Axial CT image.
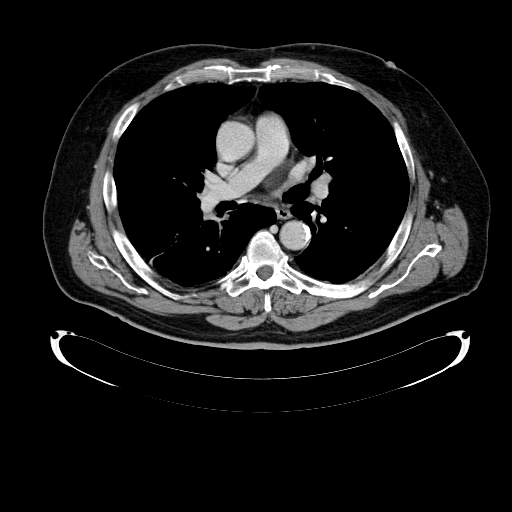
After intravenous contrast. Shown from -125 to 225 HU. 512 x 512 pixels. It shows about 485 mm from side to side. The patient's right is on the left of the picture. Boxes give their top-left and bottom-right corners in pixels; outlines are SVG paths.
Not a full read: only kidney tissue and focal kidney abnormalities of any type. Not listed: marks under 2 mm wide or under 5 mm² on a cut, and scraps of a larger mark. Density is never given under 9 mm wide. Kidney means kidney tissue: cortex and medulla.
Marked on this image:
This slice is roughly 15 cm above the level of the kidneys and shows no kidney.